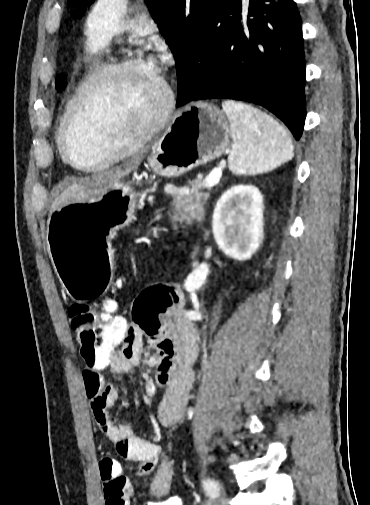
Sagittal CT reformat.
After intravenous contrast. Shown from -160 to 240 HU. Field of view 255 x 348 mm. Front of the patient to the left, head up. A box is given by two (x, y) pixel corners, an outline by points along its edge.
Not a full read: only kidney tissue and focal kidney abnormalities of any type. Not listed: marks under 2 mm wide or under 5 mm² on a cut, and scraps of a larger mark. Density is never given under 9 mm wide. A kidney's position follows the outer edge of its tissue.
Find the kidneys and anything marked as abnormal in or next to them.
Left kidney (210, 183)-(264, 263).
No focal abnormality is marked in the left kidney on this image.